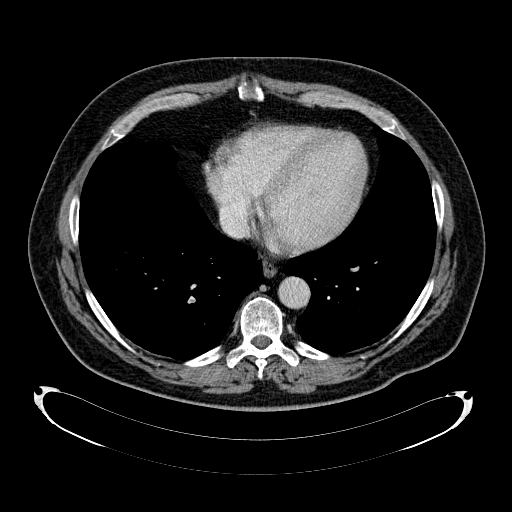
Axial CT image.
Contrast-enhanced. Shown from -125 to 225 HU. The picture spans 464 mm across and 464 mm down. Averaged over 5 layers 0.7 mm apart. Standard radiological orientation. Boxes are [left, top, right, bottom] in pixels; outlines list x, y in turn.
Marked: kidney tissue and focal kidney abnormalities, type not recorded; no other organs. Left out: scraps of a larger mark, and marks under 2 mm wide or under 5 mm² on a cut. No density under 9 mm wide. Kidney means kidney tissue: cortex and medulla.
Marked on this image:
No kidney is on this slice, which lies about 9 cm above the level of the kidneys.